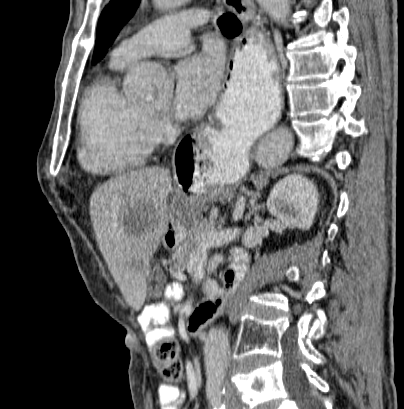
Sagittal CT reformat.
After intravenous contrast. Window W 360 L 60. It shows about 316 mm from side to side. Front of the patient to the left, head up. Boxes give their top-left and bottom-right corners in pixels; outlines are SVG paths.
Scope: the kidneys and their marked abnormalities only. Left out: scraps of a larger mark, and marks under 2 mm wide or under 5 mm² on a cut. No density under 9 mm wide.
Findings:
Left kidney x1=265 y1=174 x2=320 y2=233.
The left kidney shows no marked lesion here.